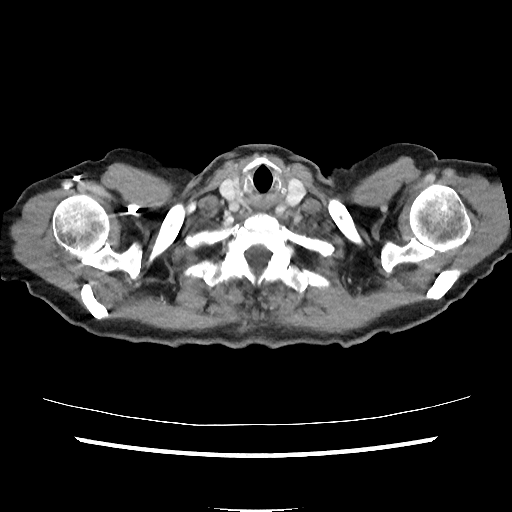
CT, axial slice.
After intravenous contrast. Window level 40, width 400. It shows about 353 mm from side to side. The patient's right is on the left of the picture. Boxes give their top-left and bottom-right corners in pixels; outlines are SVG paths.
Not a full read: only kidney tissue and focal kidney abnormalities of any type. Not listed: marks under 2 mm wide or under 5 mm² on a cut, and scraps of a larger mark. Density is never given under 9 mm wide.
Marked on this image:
The slice lies above the level of the kidneys, by about 25 cm; no kidney tissue is cut.